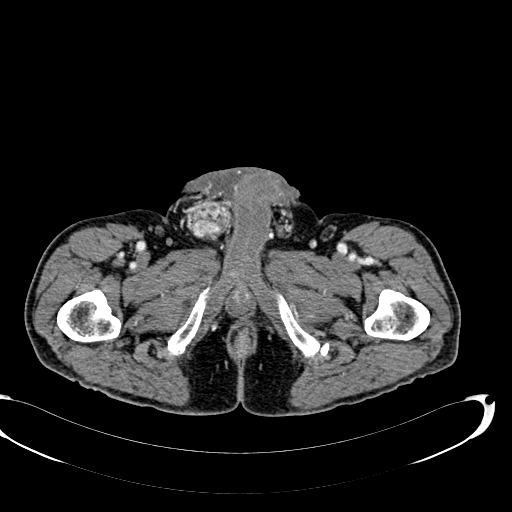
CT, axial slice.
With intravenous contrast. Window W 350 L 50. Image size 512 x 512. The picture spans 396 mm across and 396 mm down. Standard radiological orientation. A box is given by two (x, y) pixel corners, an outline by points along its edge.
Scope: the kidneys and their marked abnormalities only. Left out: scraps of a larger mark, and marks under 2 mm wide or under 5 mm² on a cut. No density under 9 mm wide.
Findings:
No kidney is on this slice, which lies about 22 cm below the level of the kidney.